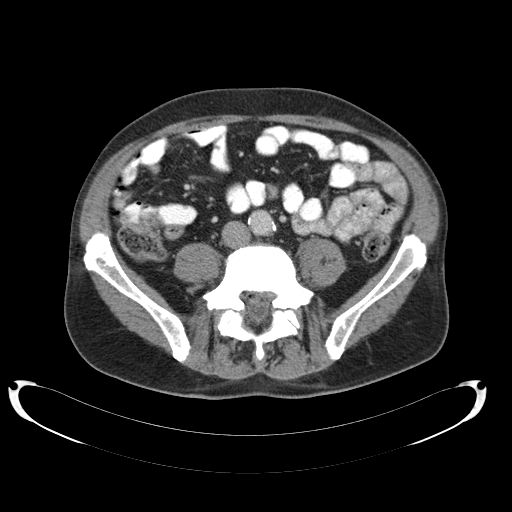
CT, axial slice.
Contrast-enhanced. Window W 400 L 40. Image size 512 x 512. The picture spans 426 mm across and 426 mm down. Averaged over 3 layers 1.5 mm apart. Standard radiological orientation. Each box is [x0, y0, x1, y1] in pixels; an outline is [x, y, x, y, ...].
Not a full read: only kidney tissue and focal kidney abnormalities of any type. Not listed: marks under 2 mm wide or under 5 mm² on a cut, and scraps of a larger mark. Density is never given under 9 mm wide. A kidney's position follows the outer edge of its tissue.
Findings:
This slice is about 3 cm below the level of the kidneys and shows no kidney.